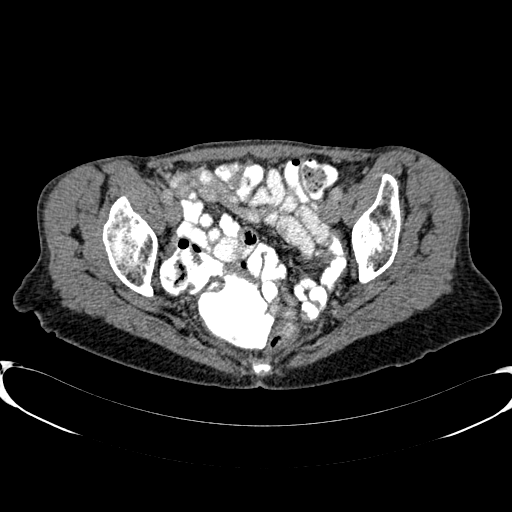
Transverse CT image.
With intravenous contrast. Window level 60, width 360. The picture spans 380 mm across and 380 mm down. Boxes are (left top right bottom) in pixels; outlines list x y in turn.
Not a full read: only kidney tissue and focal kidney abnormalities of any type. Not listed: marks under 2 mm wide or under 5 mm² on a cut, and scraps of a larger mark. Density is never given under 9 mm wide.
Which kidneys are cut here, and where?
This slice is about 12 cm below the level of the kidneys and shows no kidney.
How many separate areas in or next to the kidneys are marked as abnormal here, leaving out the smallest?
None.